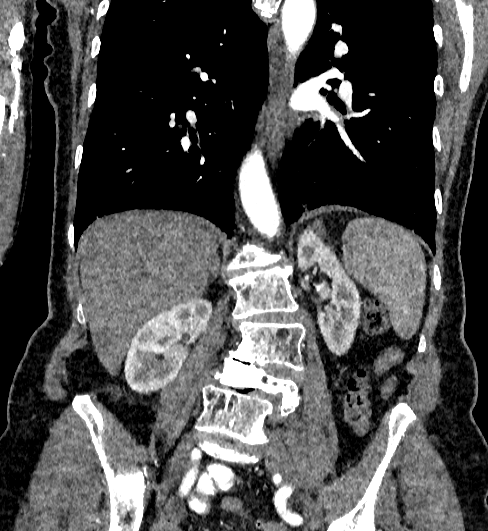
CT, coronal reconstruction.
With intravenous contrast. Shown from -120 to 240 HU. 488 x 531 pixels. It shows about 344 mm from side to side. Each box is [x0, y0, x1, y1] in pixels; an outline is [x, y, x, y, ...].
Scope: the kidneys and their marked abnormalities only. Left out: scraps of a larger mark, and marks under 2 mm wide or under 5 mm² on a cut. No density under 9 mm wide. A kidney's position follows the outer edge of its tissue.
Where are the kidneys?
Right kidney [123, 298, 214, 393]. The left renal parenchyma is at [295, 232, 362, 356].
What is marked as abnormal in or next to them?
No focal abnormality is marked in either kidney on this image.